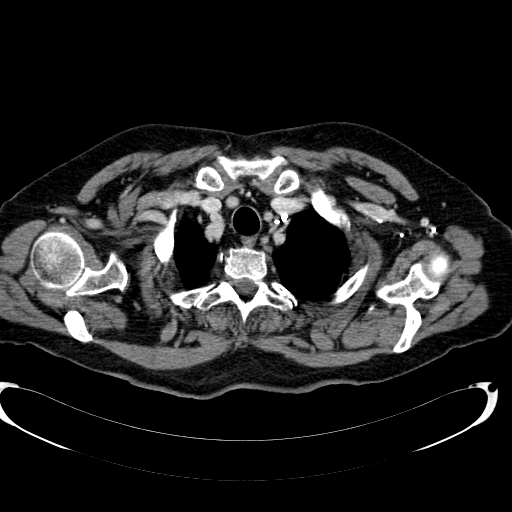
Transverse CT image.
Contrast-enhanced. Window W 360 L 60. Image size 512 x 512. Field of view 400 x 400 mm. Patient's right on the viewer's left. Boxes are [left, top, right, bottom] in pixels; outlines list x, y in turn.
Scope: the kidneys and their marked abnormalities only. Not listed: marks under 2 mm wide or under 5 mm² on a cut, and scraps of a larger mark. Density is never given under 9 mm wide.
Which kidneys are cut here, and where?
No kidney is on this slice, which lies about 27 cm above the level of the kidneys.
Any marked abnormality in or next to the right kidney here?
No.
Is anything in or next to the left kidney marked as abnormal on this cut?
No.